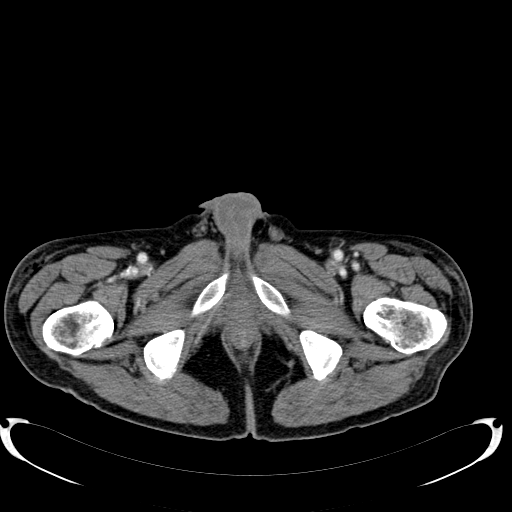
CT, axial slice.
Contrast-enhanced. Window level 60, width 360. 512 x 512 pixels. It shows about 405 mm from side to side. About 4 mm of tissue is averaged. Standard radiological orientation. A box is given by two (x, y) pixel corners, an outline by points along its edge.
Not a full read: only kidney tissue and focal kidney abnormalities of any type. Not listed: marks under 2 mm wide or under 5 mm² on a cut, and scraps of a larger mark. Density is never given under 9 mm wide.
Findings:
The slice lies below the level of the kidney, by roughly 20 cm; no kidney tissue is cut.